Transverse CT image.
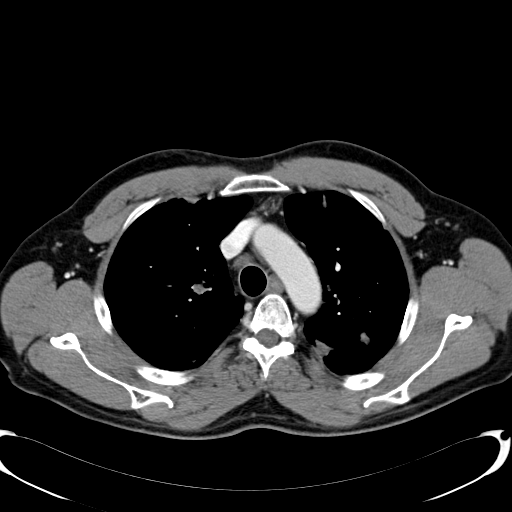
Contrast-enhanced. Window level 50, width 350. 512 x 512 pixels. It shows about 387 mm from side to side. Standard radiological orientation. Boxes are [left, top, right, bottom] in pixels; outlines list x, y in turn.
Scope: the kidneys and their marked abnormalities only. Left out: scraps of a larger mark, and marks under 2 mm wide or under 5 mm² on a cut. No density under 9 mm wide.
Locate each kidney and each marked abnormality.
No kidney is on this slice, which lies roughly 18 cm above the level of the kidney.